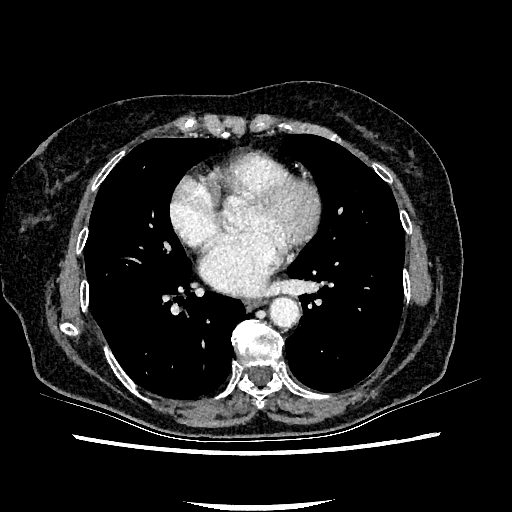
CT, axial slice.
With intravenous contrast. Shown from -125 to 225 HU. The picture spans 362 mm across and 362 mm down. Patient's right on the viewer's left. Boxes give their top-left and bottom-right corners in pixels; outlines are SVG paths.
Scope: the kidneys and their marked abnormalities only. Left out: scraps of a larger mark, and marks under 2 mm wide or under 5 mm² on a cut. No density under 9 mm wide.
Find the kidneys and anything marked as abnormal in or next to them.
This slice is about 11 cm above the level of the kidneys and shows no kidney.